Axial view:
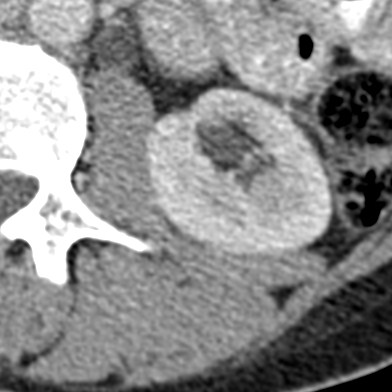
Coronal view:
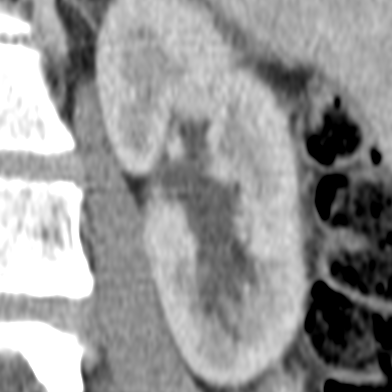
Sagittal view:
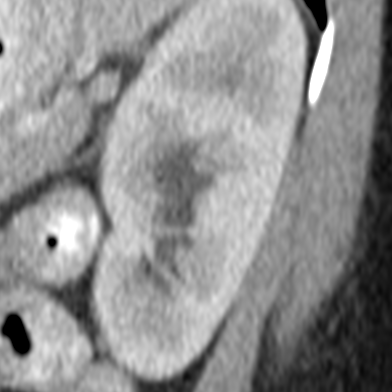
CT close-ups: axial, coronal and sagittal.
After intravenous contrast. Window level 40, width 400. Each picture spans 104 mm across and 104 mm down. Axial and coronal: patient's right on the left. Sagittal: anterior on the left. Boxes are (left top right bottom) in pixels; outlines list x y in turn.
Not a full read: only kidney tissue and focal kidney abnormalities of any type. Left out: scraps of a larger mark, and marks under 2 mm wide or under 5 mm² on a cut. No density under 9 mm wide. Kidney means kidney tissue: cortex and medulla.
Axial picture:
Left kidney (144 86 336 259).
No focal abnormality is marked in the left kidney on this image.
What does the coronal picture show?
Left kidney tissue: (92 0 312 391).
The left kidney shows no marked focal abnormality here.
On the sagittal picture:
The left renal parenchyma is at (89 0 309 383).
No focal abnormality is recorded in the left kidney on this cut.